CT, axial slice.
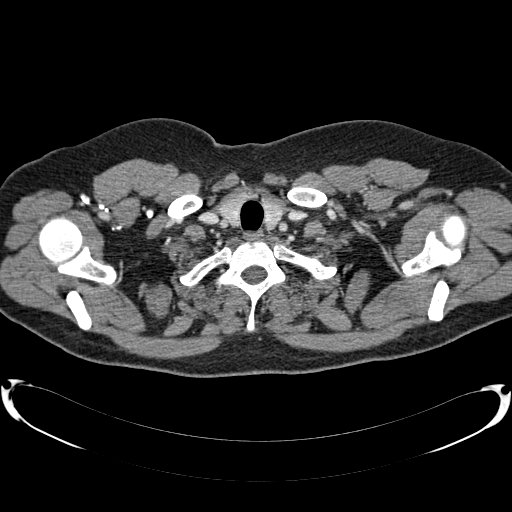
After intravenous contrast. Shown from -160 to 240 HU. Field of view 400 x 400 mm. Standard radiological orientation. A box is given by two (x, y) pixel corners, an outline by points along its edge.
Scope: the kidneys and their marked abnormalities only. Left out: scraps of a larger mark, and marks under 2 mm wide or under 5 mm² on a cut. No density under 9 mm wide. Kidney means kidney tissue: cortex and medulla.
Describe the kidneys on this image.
No kidney is on this slice, which lies about 28 cm above the level of the kidneys.